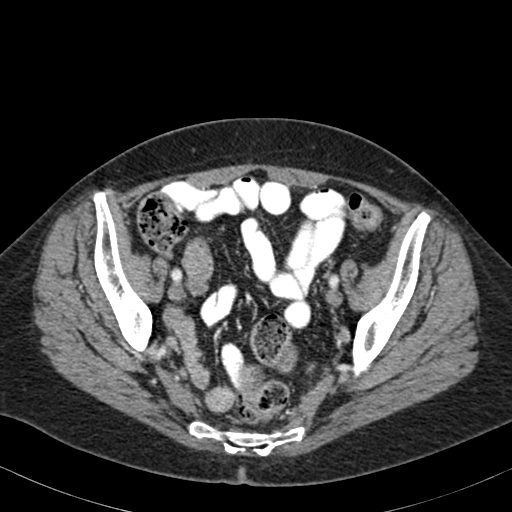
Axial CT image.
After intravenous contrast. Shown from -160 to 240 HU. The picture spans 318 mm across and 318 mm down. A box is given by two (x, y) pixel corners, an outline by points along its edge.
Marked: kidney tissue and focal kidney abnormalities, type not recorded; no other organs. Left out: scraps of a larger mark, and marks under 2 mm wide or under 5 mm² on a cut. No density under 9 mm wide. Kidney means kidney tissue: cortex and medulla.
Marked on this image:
The slice lies below the level of the kidneys, by about 13 cm; no kidney tissue is cut.